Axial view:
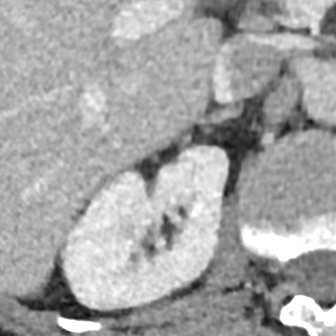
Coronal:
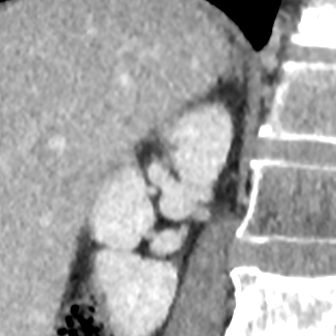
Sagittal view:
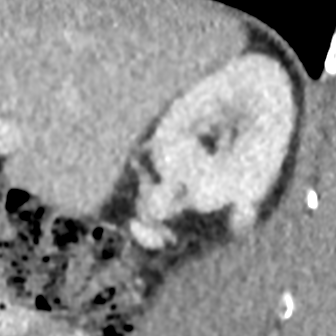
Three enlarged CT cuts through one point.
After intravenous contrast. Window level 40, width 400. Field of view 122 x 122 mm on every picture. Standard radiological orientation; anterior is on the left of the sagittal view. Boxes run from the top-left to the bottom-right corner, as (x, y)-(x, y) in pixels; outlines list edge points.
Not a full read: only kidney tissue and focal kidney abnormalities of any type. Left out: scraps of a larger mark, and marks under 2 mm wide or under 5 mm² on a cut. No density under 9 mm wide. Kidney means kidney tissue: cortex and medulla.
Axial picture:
Right kidney tissue: outline (202, 146) (220, 148) (224, 150) (228, 156) (228, 167) (220, 199) (221, 215) (218, 239) (214, 244) (214, 253) (211, 261) (204, 272) (183, 286) (172, 290) (162, 298) (150, 300) (135, 307) (122, 307) (116, 311) (98, 311) (96, 309) (89, 309) (81, 306) (81, 302) (76, 297) (65, 277) (65, 252) (68, 240) (72, 233) (72, 228) (86, 214) (87, 208) (93, 199) (118, 176) (122, 174) (137, 174) (142, 179) (146, 203) (157, 211) (153, 216) (132, 223) (125, 229) (124, 249) (127, 257) (131, 260) (146, 260) (155, 257) (174, 243) (174, 239) (184, 224) (186, 213) (185, 207) (180, 203) (172, 204) (167, 208) (160, 208) (158, 204) (158, 188) (160, 186) (161, 176) (176, 157) (189, 149) (199, 148).
No focal abnormality is marked in the right kidney on this image.
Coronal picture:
Right kidney tissue: in two parts, outline (130, 171) (136, 172) (142, 178) (143, 186) (151, 203) (151, 213) (154, 223) (151, 230) (138, 242) (133, 251) (146, 260) (170, 262) (177, 274) (173, 287) (172, 299) (166, 316) (157, 327) (151, 330) (144, 330) (139, 334) (125, 333) (114, 319) (112, 309) (104, 298) (103, 283) (97, 274) (97, 251) (100, 244) (97, 237) (97, 219) (100, 209) (100, 199) (112, 183) and outline (213, 106) (220, 108) (225, 113) (226, 120) (231, 127) (230, 147) (222, 167) (218, 171) (209, 188) (200, 191) (190, 188) (186, 183) (180, 180) (179, 171) (175, 166) (174, 158) (167, 146) (164, 134) (186, 117) (196, 116).
The right kidney shows no marked lesion here.
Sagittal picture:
Right kidney tissue: outline (245, 54) (262, 55) (272, 60) (280, 67) (288, 84) (293, 113) (289, 125) (289, 144) (276, 171) (270, 191) (263, 199) (256, 200) (251, 204) (250, 225) (234, 226) (232, 224) (234, 206) (231, 203) (226, 203) (216, 210) (200, 211) (196, 208) (192, 196) (186, 194) (178, 186) (164, 182) (159, 162) (152, 148) (152, 143) (156, 131) (183, 94) (218, 71) (224, 64).
No focal abnormality is marked in the right kidney on this image.